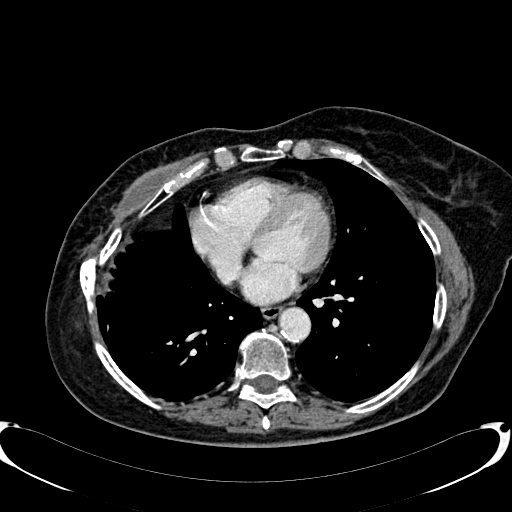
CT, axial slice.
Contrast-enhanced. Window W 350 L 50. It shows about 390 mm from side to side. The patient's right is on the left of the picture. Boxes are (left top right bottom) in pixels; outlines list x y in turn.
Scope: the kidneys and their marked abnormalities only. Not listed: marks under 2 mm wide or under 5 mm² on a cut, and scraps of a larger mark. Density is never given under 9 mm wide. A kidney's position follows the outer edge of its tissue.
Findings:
The slice lies above the level of the kidney, by about 10 cm; no kidney tissue is cut.